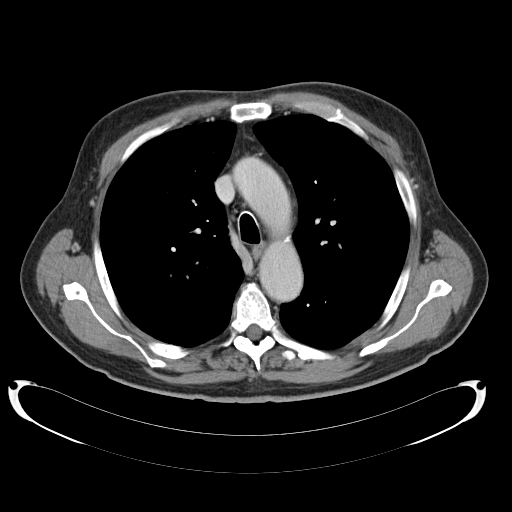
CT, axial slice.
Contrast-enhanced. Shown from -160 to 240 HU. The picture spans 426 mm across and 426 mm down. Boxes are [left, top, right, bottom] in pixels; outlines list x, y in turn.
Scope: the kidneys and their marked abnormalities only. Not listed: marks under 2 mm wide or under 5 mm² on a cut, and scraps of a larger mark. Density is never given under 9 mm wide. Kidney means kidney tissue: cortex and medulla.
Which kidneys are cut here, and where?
This slice is about 18 cm above the level of the kidneys and shows no kidney.
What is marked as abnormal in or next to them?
None.